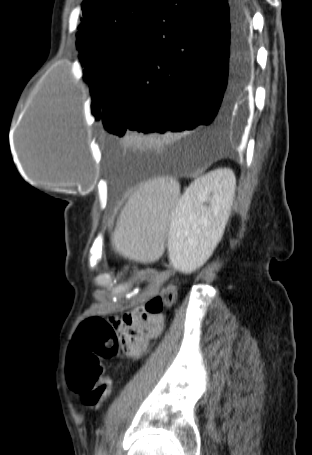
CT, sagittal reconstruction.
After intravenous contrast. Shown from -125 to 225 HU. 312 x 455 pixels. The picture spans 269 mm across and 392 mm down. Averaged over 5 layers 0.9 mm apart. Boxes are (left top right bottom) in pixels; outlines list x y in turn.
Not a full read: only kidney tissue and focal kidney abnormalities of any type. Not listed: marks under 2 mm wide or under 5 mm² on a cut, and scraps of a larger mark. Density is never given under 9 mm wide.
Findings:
Left kidney tissue: outline (218 167 231 168 236 177 235 196 233 198 233 204 224 230 223 239 217 245 209 259 199 269 191 274 179 273 173 268 169 259 167 249 168 227 173 212 185 189 194 180).